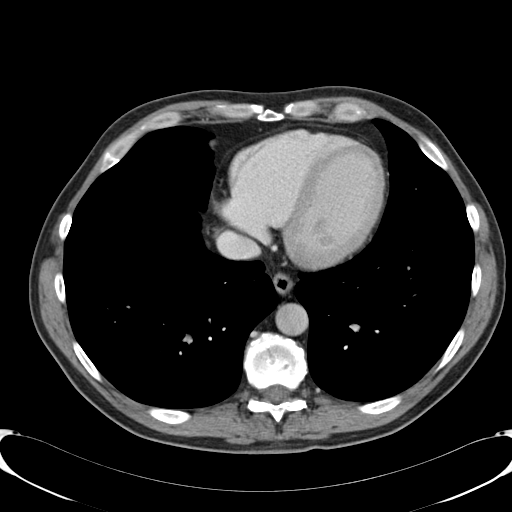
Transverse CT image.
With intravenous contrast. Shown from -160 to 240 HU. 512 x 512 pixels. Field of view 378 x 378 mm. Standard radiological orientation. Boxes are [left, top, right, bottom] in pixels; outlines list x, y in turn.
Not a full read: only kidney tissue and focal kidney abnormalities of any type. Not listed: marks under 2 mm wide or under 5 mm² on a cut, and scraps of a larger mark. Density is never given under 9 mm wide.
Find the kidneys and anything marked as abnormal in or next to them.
This slice is about 7 cm above the level of the kidney and shows no kidney.